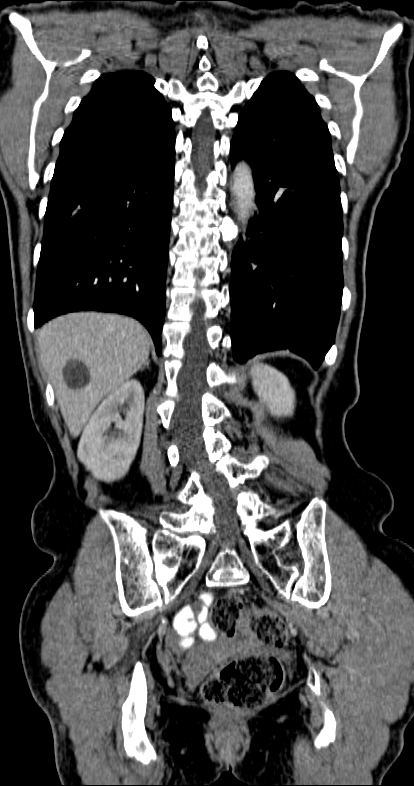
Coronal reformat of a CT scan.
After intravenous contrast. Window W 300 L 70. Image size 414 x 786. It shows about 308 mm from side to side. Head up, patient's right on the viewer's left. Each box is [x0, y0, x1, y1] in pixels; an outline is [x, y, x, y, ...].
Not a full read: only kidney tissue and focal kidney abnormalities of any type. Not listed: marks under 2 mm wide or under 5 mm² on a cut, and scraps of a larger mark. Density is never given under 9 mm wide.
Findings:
Right kidney tissue: outline [130, 379, 138, 379, 144, 391, 143, 427, 137, 448, 137, 453, 125, 475, 120, 480, 117, 480, 115, 482, 101, 482, 97, 480, 88, 470, 84, 469, 77, 453, 78, 445, 83, 429, 97, 407, 110, 393, 115, 391, 122, 383]. Left kidney tissue: outline [256, 363, 266, 363, 268, 365, 271, 365, 286, 375, 287, 380, 291, 384, 296, 394, 295, 411, 291, 413, 290, 417, 275, 417, 273, 413, 267, 409, 264, 404, 260, 401, 260, 397, 253, 390, 252, 380, 250, 375, 252, 372, 252, 365].
No focal abnormality is marked in either kidney on this image.